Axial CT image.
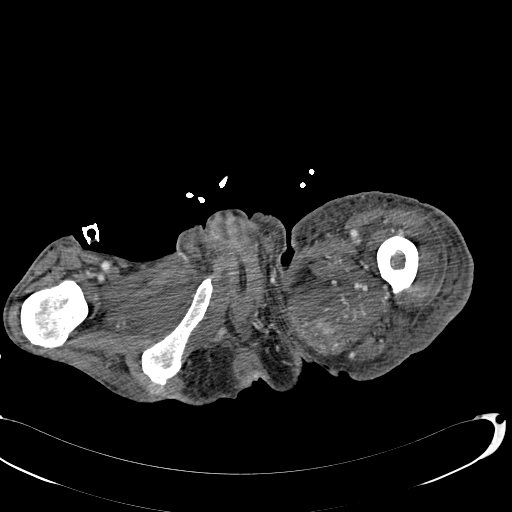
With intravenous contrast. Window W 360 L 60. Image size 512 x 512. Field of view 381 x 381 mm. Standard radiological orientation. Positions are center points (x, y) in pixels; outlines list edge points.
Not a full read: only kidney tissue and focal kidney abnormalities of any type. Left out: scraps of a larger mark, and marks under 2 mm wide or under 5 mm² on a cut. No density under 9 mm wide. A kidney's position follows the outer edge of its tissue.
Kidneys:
This slice is roughly 18 cm below the level of the kidney and shows no kidney.